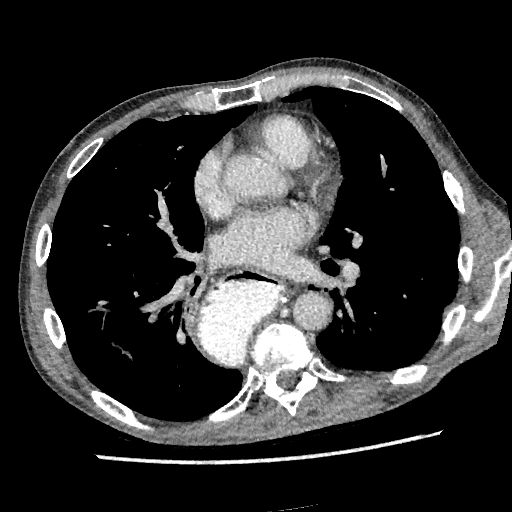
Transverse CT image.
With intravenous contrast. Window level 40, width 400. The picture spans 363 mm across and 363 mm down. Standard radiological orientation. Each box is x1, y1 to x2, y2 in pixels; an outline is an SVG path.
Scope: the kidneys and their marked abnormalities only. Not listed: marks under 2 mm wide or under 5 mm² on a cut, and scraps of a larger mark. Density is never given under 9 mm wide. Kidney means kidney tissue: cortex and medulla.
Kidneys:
The slice lies above the level of the kidneys, by about 8 cm; no kidney tissue is cut.